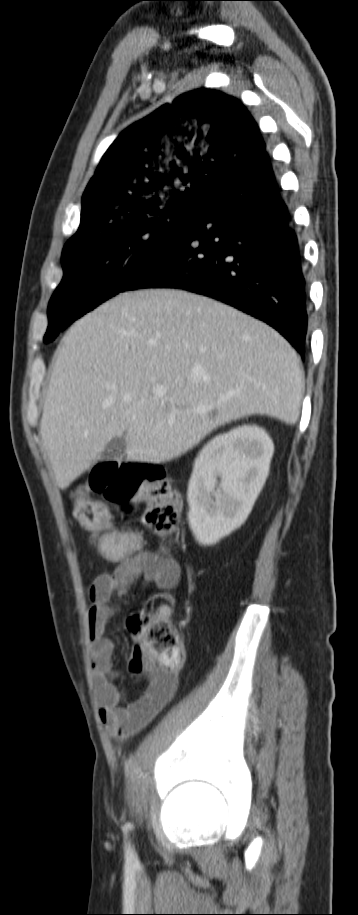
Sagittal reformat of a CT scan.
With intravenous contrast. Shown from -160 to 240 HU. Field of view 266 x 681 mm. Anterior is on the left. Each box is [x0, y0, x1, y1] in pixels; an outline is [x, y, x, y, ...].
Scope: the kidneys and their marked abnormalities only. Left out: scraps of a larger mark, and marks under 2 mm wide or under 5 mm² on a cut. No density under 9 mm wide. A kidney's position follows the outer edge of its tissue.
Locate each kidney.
Right kidney tissue: [186, 423, 276, 547].
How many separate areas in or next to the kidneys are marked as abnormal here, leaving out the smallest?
None.
The right kidney shows no marked lesion here.